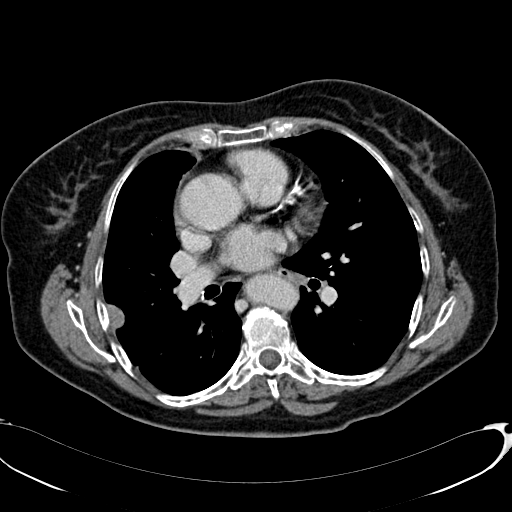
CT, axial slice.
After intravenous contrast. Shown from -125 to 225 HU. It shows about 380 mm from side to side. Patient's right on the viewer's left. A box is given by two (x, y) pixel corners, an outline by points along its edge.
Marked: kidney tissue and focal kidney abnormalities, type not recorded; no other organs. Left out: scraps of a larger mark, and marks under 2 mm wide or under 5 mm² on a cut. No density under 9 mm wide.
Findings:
This slice is about 13 cm above the level of the kidneys and shows no kidney.